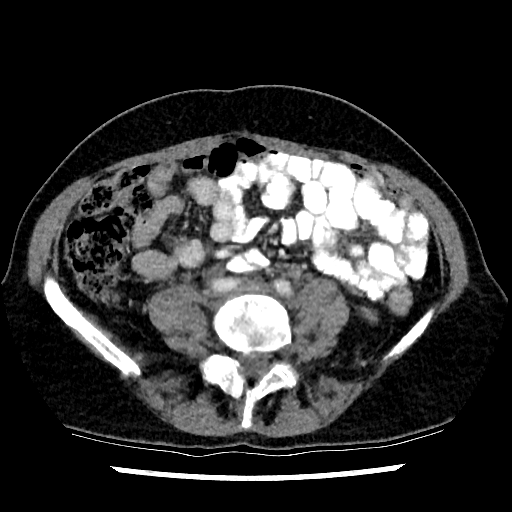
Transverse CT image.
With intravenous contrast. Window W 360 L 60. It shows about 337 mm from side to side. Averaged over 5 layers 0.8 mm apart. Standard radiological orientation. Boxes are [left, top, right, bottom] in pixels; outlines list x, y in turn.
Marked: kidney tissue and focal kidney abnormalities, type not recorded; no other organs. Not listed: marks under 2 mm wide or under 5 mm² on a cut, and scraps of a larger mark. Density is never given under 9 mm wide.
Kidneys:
This slice is about 3 cm below the level of the kidneys and shows no kidney.